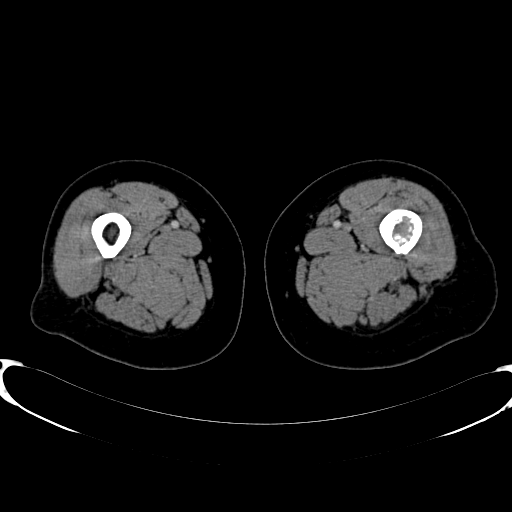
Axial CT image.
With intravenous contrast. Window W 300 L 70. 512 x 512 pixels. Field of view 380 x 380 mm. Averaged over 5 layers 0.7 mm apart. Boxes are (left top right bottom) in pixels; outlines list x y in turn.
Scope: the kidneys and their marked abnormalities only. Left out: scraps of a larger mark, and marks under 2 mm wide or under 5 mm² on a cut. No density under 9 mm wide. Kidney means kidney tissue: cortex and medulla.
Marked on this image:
The slice lies below the level of the kidneys, by roughly 30 cm; no kidney tissue is cut.